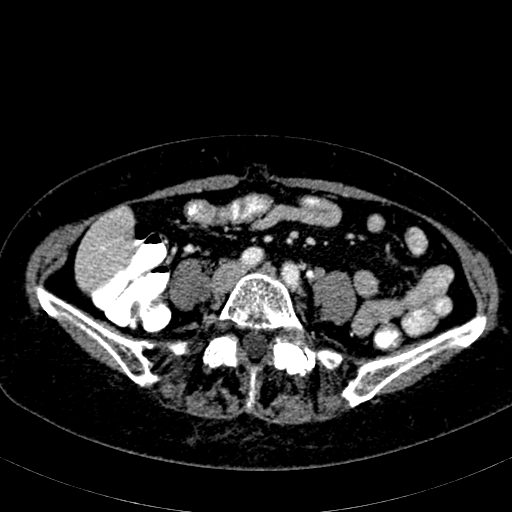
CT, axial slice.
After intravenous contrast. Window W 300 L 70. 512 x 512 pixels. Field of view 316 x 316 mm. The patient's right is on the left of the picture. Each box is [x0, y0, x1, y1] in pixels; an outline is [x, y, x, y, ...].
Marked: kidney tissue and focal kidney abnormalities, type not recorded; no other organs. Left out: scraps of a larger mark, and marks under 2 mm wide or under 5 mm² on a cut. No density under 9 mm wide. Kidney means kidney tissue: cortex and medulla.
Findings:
No kidney is on this slice, which lies about 5 cm below the level of the kidneys.